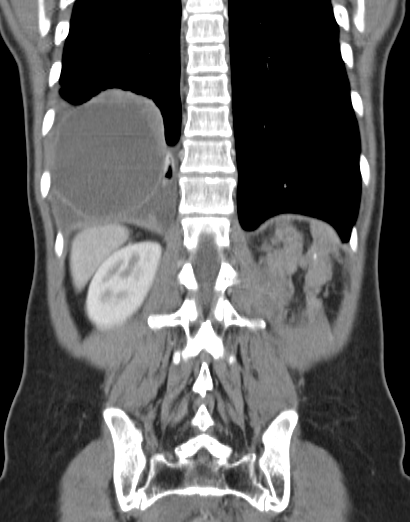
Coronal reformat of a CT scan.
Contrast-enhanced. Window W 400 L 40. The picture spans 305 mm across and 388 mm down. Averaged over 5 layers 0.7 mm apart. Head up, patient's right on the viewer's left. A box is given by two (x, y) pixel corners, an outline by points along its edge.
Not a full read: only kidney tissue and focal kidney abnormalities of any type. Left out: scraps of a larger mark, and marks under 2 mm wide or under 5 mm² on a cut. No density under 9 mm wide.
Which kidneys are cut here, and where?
Right kidney (85, 240)-(163, 327). On the left, this cut meets only the focal abnormality; it joins the kidney tissue on other slices.
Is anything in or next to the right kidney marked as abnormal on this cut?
No. The right kidney shows no marked focal abnormality here.
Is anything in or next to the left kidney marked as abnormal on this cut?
Yes. 7.7 x 6.3 cm focal abnormality of the left kidney, outline (282, 219) (290, 220) (293, 227) (297, 229) (302, 235) (303, 239) (301, 244) (303, 246) (302, 249) (304, 252) (306, 252) (315, 241) (311, 233) (312, 222) (320, 223) (325, 228) (328, 228) (332, 232) (334, 232) (332, 234) (337, 239) (337, 250) (339, 255) (331, 257) (331, 278) (321, 288) (319, 292) (318, 300) (320, 303) (321, 312) (314, 318) (310, 318) (308, 316) (311, 310) (307, 308) (310, 303) (305, 292) (307, 282) (305, 276) (307, 273) (306, 270) (299, 268) (295, 274) (288, 274) (285, 276) (291, 281) (294, 288) (289, 302) (286, 304) (275, 306) (269, 299) (273, 296) (269, 294) (264, 288) (263, 283) (267, 281) (267, 278) (262, 276) (264, 272) (267, 271) (264, 261) (270, 251) (262, 249) (262, 245) (271, 244) (273, 240) (277, 237) (274, 235) (277, 226) (277, 221); mean about 60 HU.